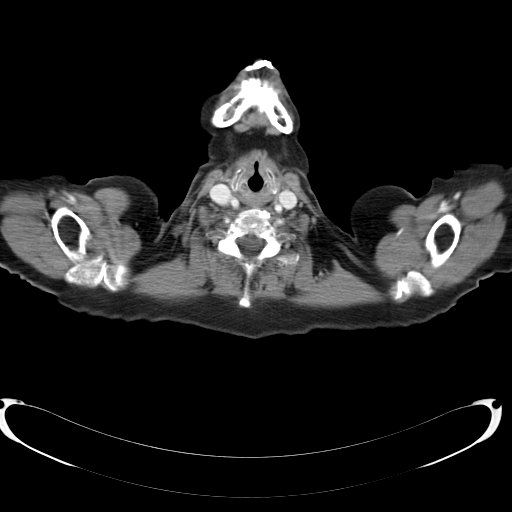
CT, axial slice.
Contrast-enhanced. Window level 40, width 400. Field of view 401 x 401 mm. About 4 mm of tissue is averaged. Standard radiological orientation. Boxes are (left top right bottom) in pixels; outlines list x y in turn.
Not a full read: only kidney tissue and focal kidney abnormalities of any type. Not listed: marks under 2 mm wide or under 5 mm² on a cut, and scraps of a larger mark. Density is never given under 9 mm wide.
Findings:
No kidney is on this slice, which lies roughly 25 cm above the level of the kidneys.